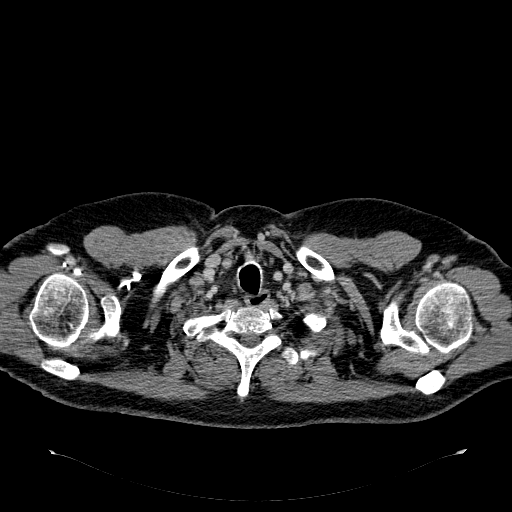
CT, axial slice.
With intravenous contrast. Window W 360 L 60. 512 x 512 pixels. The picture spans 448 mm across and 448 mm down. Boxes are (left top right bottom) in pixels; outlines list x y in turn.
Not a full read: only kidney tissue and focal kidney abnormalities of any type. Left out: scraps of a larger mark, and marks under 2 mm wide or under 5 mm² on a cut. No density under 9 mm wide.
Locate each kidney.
The slice lies above the level of the kidneys, by roughly 29 cm; no kidney tissue is cut.
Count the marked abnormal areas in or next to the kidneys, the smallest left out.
None.